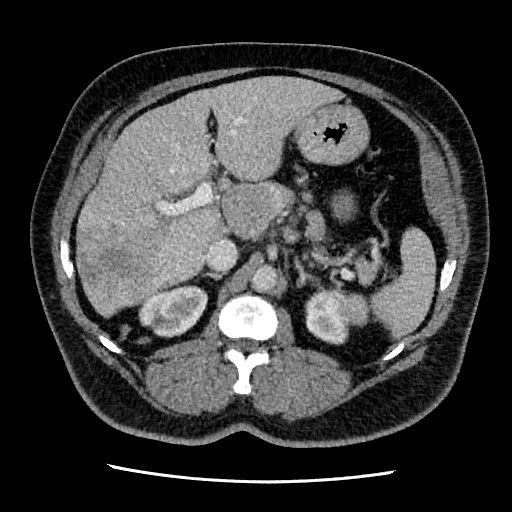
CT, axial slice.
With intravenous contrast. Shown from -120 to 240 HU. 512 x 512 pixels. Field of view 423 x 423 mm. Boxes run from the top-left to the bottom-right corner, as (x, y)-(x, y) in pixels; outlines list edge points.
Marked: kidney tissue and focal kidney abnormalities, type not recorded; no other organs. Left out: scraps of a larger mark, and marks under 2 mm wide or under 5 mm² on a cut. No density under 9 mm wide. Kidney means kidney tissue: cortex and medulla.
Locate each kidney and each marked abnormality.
Right kidney tissue: outline (184, 287) (200, 288) (207, 294) (208, 297) (206, 308) (204, 309) (201, 317) (190, 329) (188, 329) (185, 333) (181, 335) (163, 337) (156, 335) (154, 333) (154, 330) (150, 326) (141, 324) (139, 318) (140, 308) (143, 306) (146, 300) (149, 299) (151, 296) (165, 293) (168, 290); the slice crosses its upper third. Left kidney tissue: outline (325, 291) (337, 293) (340, 295) (339, 310) (348, 328) (347, 337) (344, 341) (340, 343) (331, 343) (317, 338) (311, 333) (307, 325) (308, 302) (316, 294); the slice crosses its upper third.
No focal abnormality is recorded in either kidney on this cut.